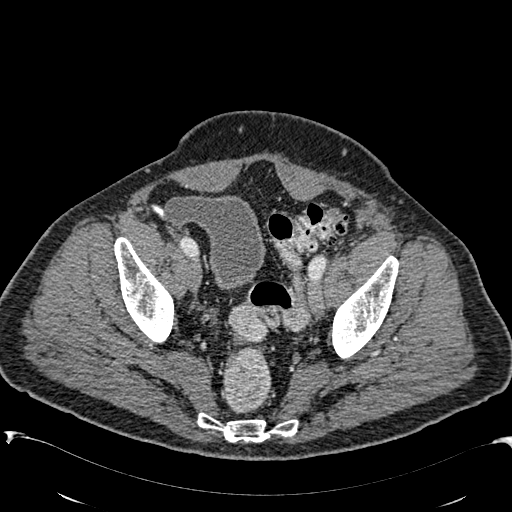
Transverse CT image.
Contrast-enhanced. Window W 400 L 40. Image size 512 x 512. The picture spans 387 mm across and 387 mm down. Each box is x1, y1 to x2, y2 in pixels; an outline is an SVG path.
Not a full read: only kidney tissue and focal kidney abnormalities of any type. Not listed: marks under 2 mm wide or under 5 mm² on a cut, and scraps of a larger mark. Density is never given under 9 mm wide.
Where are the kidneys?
The slice lies below the level of the kidneys, by roughly 13 cm; no kidney tissue is cut.
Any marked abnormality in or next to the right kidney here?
No.
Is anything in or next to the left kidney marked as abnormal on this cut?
No.